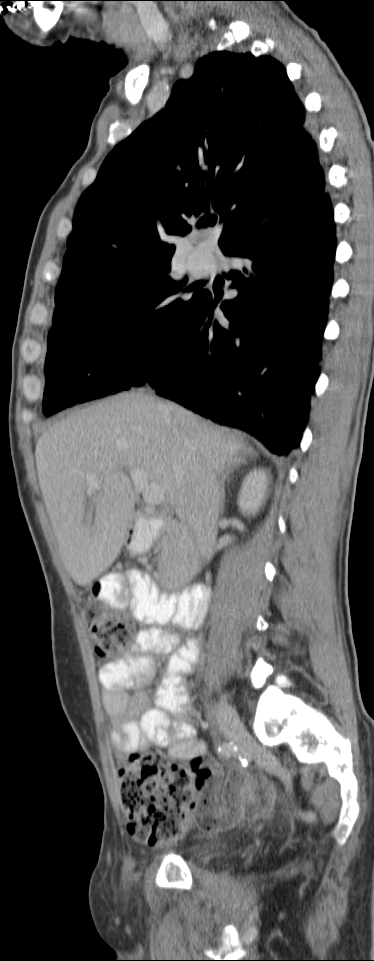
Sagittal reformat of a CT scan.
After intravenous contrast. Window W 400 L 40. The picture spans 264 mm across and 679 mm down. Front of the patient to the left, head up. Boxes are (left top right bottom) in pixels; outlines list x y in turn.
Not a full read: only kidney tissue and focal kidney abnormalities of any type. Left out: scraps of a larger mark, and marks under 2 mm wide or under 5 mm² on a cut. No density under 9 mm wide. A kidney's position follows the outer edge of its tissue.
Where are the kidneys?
Right kidney tissue: outline (255 469 266 469 269 471 271 475 271 483 267 498 263 506 252 517 247 517 241 512 239 506 241 486 245 476).
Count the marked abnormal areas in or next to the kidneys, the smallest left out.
None.
No focal abnormality is marked in the right kidney on this image.